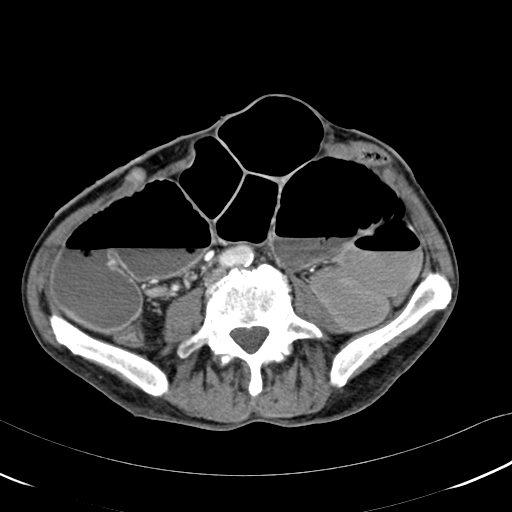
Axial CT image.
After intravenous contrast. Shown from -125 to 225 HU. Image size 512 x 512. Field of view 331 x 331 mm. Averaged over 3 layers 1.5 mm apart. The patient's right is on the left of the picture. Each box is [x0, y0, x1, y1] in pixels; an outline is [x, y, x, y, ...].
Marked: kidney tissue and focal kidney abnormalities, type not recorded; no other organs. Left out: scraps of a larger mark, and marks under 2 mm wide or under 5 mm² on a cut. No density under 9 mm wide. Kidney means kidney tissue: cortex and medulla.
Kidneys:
No kidney is on this slice, which lies about 6 cm below the level of the kidneys.